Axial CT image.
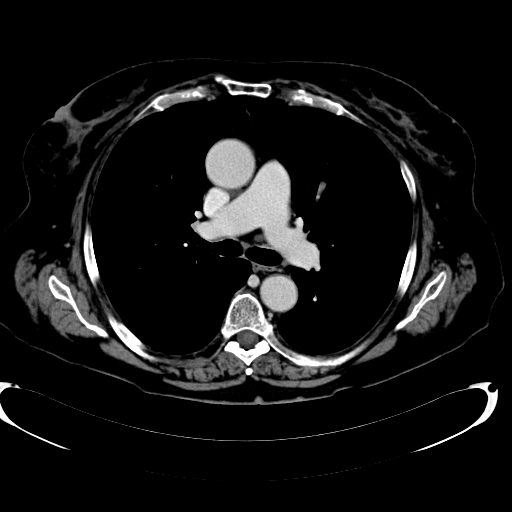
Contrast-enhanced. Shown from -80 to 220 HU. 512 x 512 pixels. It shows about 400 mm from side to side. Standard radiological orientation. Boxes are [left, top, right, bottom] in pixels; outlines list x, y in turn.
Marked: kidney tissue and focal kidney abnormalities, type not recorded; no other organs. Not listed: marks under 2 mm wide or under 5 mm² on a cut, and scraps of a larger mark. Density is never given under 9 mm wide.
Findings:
This slice is about 17 cm above the level of the kidneys and shows no kidney.